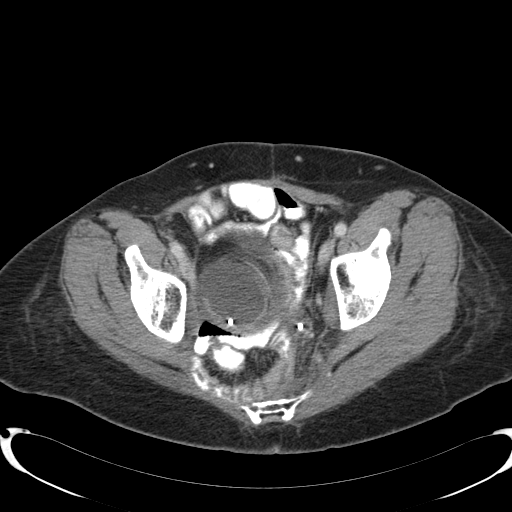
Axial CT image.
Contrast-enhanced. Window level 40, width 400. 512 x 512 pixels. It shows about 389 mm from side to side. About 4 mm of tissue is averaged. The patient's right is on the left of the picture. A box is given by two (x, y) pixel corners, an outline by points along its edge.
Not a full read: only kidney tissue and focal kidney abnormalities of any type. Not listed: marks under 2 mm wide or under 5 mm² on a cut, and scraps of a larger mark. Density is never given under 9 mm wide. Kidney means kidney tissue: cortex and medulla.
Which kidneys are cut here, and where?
The slice lies below the level of the kidneys, by about 15 cm; no kidney tissue is cut.
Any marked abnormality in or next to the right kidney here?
No.
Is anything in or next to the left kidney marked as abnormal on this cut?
No.